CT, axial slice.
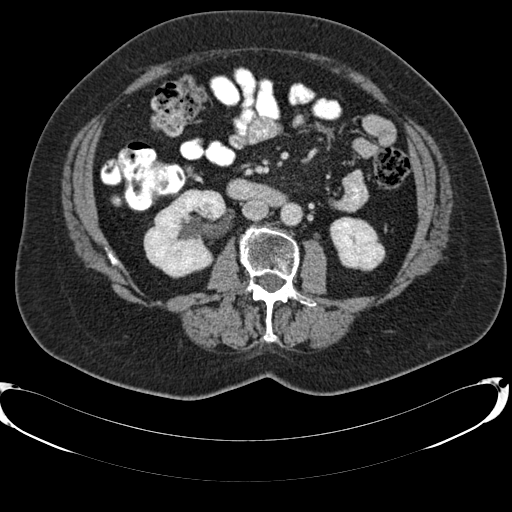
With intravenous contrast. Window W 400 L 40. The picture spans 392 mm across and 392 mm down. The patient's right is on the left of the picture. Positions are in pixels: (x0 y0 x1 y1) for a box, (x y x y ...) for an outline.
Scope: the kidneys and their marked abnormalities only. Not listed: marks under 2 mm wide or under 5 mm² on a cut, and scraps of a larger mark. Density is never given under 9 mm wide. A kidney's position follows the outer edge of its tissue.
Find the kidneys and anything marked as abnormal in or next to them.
Right kidney tissue: outline (193 189 202 192 212 191 218 193 224 200 225 211 220 217 216 217 214 220 213 217 210 217 200 210 194 210 182 220 178 229 171 238 172 241 176 243 184 242 186 240 199 240 212 256 212 262 205 268 194 273 188 274 183 277 174 277 160 267 156 266 147 258 146 235 155 225 155 217 159 213 167 208 172 202 177 200 184 192 191 191). Left kidney tissue: outline (342 217 359 218 364 222 368 223 376 232 377 238 385 247 385 254 383 260 375 267 369 270 360 270 357 268 347 266 340 258 332 239 330 226); the slice crosses its lower pole.
No abnormality is recorded in either kidney on this cut.